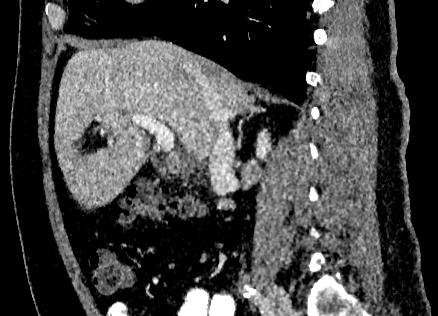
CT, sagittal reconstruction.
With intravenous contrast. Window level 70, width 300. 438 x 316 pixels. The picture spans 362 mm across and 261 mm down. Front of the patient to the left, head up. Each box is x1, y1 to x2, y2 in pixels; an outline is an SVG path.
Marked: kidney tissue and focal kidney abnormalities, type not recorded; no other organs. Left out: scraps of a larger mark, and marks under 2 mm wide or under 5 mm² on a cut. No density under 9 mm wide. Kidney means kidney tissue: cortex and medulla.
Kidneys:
Right kidney tissue: outline M263 130H266L270 137L272 151L267 157L260 158L256 152V144L257 139Z.
The right kidney shows no marked focal lesion here.